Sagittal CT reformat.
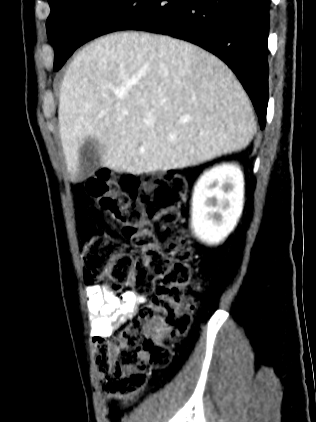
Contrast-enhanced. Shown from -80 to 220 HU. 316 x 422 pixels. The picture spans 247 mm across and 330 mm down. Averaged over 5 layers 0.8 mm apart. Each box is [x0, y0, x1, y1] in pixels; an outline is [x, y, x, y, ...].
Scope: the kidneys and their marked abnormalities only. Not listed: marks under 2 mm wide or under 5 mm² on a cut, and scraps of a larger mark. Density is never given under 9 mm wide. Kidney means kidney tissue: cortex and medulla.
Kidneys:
Right kidney tissue: [188, 163, 247, 245].
No focal abnormality is marked in the right kidney on this image.